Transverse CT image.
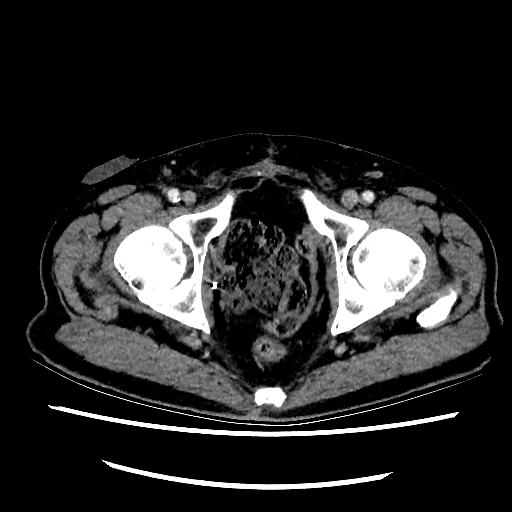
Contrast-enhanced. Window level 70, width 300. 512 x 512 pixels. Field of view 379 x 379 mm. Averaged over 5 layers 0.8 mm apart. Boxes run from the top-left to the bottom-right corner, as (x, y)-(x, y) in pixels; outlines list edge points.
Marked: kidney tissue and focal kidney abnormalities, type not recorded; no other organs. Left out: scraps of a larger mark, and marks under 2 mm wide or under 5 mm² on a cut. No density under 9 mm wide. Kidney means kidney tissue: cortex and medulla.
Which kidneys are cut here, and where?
No kidney is on this slice, which lies roughly 18 cm below the level of the kidneys.
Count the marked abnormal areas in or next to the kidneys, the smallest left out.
None.